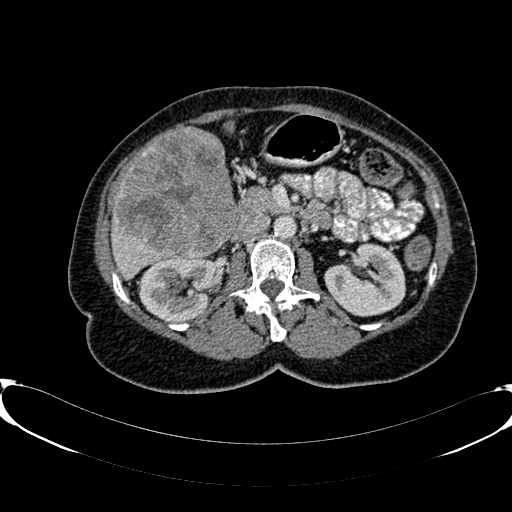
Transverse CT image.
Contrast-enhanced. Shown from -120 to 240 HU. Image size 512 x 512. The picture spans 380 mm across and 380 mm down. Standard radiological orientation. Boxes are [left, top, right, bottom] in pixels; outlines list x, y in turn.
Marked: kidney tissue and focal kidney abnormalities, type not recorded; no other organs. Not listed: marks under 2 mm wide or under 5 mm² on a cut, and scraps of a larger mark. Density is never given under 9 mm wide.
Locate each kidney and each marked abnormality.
The right renal parenchyma is at [138, 256, 220, 323]. The left renal parenchyma is at [323, 242, 408, 319], at the level of its middle third.
No focal abnormality is marked in either kidney on this image.